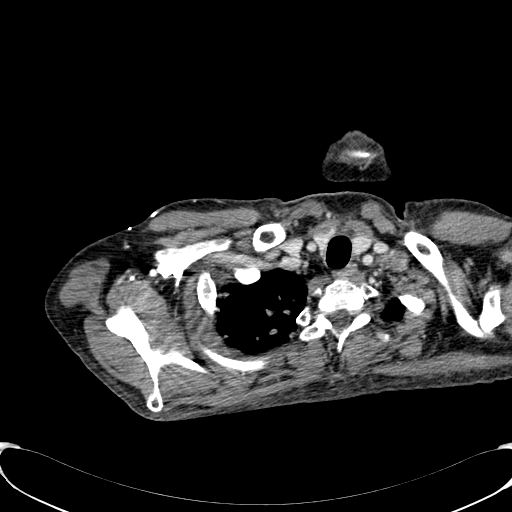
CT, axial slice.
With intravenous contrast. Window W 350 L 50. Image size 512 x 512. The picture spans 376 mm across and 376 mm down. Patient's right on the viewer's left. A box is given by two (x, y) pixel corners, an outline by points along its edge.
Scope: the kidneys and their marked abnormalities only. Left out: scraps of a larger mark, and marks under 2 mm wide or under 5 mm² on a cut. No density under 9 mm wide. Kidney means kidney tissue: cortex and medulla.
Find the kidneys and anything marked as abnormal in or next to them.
No kidney is on this slice, which lies roughly 25 cm above the level of the kidneys.